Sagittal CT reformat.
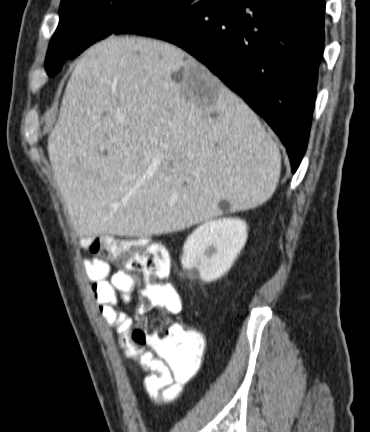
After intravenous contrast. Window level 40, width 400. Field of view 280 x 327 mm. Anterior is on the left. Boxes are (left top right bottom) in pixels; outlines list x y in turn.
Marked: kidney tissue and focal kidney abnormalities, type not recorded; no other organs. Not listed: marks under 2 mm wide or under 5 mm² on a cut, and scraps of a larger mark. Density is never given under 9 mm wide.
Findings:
Right kidney tissue: outline (211 220 242 220 246 224 247 238 246 243 225 275 223 275 219 279 215 279 213 281 203 283 199 280 199 271 195 267 188 269 186 271 187 274 184 273 184 269 182 267 182 256 184 254 186 240 189 236 199 226 202 224 207 224).
12 by 10 mm focal lesion of the right kidney, anterior lower third, at (184 266 200 280); mean about 30 HU, darker than the nearby kidney tissue (about 155 HU).